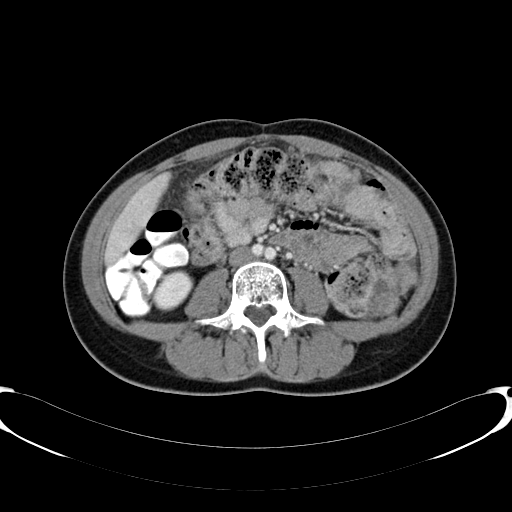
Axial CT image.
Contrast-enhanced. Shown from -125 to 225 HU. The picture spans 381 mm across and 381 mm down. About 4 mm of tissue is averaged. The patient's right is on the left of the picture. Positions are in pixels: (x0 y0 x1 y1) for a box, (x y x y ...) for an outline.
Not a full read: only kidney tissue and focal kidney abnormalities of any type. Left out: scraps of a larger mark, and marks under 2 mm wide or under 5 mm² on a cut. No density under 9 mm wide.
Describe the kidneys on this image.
Right kidney tissue: outline (175 273 181 273 186 275 191 280 191 289 187 297 181 303 172 309 160 308 156 304 155 301 156 292 158 288 160 287 161 283 168 276), cut through its lower pole. No left kidney on this image.
No focal abnormality is marked in the right kidney on this image.